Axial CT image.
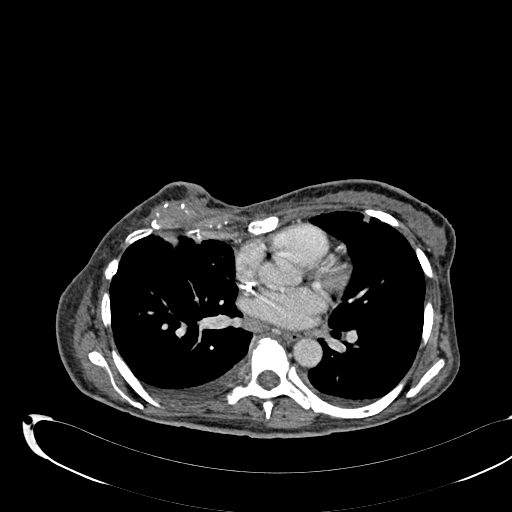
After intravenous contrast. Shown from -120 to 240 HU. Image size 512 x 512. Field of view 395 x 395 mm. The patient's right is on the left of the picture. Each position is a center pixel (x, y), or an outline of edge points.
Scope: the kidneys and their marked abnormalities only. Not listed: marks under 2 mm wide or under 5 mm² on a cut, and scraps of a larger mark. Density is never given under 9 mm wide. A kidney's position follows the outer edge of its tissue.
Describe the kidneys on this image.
No kidney is on this slice, which lies about 10 cm above the level of the kidneys.